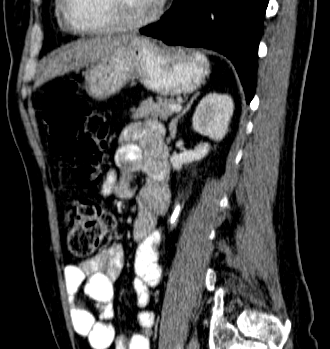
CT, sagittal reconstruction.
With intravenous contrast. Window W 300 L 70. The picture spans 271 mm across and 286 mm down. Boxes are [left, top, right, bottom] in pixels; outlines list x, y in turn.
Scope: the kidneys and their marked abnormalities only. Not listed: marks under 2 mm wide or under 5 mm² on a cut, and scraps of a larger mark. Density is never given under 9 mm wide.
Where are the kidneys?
Left kidney tissue: [191, 91, 234, 141].
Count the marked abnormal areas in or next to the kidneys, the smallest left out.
None.
No focal abnormality is marked in the left kidney on this image.